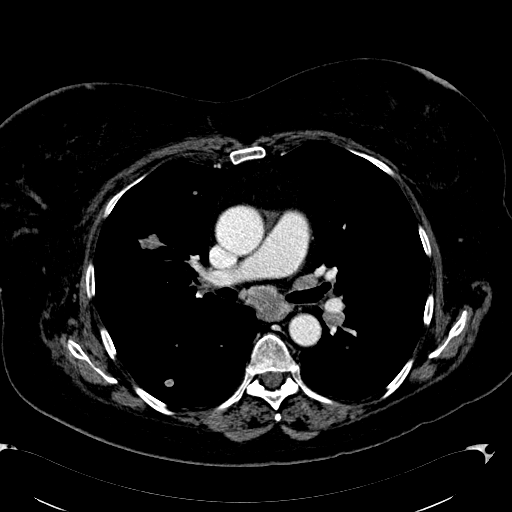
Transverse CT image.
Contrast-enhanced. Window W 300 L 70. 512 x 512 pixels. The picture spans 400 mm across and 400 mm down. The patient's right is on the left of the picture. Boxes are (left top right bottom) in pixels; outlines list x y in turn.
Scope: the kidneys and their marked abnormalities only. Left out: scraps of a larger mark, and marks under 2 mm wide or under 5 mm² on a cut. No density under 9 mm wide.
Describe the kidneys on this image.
This slice is about 13 cm above the level of the kidneys and shows no kidney.